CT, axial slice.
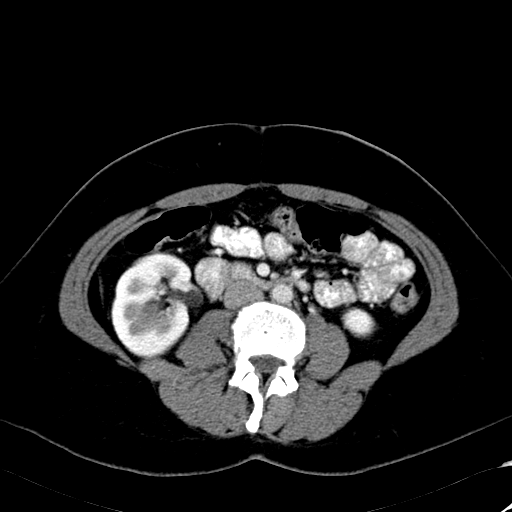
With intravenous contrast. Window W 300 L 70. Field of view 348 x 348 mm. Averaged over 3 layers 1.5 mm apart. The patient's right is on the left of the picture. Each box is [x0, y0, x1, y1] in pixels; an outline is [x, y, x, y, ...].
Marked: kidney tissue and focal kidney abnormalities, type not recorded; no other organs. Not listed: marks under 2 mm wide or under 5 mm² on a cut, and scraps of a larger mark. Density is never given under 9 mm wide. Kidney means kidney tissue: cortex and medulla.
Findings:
Right kidney tissue: outline [152, 254, 171, 254, 179, 258, 189, 266, 191, 270, 190, 281, 185, 285, 176, 285, 168, 282, 163, 283, 157, 291, 158, 295, 155, 300, 162, 314, 166, 313, 178, 304, 184, 306, 188, 312, 188, 325, 182, 337, 166, 351, 156, 356, 145, 357, 127, 349, 120, 338, 117, 336, 112, 321, 112, 306, 117, 296, 116, 287, 120, 277, 132, 265], cut through its middle third. Left kidney tissue: outline [354, 309, 363, 310, 370, 316, 373, 321, 372, 330, 364, 336, 356, 336, 344, 324, 344, 316, 348, 312], at the level of its lower third.
No abnormality is recorded in either kidney on this cut.